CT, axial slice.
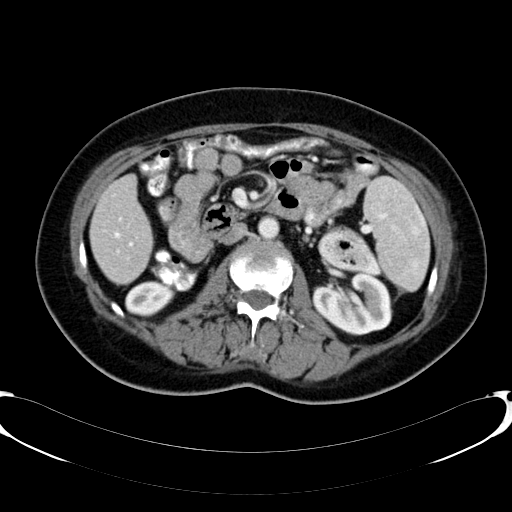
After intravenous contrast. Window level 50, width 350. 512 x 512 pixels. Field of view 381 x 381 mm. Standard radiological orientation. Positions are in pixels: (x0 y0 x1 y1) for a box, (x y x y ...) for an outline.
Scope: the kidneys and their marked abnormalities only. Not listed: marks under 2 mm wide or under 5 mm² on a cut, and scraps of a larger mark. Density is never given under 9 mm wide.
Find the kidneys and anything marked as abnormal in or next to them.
Right kidney tissue: (124 280 175 318); the slice crosses its lower pole. The left renal parenchyma is at (311 272 393 337), at the level of its mid portion.
No focal abnormality is marked in either kidney on this image.